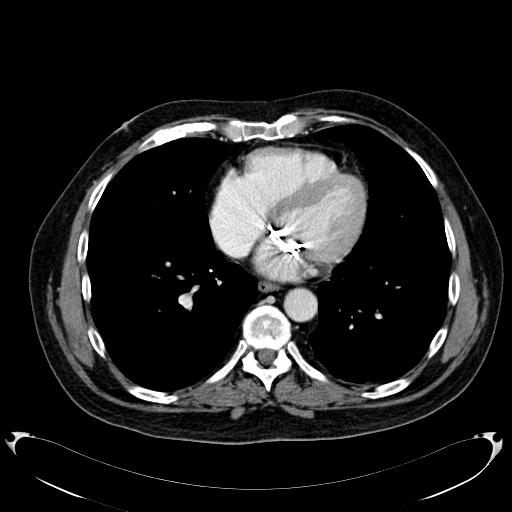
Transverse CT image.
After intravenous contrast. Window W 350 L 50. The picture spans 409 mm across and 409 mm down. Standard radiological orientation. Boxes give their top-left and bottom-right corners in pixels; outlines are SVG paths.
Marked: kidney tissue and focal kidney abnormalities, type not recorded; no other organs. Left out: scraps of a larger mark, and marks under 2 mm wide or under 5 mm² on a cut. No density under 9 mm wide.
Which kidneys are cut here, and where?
No kidney is on this slice, which lies roughly 7 cm above the level of the kidneys.
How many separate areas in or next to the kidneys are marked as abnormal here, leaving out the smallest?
None.